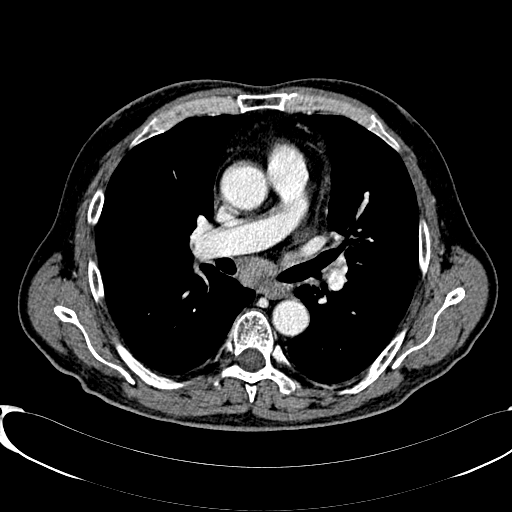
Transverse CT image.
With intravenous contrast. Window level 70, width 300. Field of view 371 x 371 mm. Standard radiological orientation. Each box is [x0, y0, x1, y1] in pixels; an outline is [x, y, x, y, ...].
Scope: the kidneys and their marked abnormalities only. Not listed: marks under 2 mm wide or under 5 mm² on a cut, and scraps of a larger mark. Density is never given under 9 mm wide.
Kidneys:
This slice is roughly 14 cm above the level of the kidneys and shows no kidney.